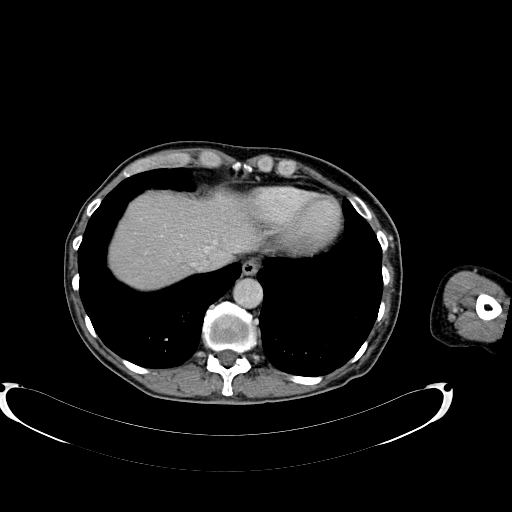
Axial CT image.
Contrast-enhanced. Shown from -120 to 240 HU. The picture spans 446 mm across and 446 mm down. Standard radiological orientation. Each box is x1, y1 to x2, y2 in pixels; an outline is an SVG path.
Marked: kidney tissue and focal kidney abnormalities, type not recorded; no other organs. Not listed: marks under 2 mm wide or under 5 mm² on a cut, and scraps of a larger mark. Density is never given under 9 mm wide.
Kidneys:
This slice is about 4 cm above the level of the kidneys and shows no kidney.